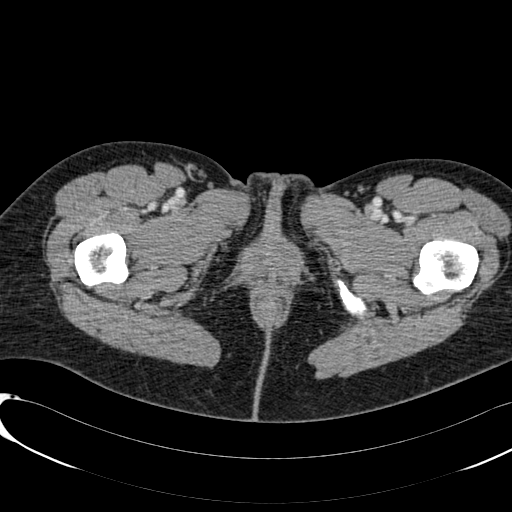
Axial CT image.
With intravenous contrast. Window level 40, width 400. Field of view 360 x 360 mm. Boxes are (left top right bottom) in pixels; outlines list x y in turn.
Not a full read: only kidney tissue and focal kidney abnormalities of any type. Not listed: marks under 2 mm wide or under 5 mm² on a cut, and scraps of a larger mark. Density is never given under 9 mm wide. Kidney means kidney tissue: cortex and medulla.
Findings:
This slice is roughly 22 cm below the level of the kidneys and shows no kidney.